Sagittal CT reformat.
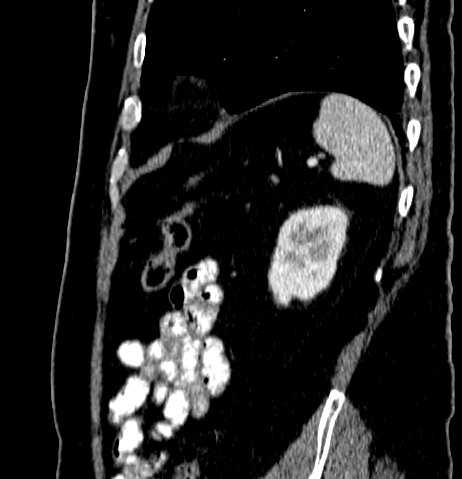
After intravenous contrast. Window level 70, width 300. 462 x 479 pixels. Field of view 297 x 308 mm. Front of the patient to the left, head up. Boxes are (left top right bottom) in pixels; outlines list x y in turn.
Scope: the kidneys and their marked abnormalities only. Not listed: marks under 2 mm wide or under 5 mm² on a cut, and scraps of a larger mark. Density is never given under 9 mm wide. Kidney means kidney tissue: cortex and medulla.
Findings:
The left renal parenchyma is at (267 206 348 306).
No focal abnormality is marked in the left kidney on this image.